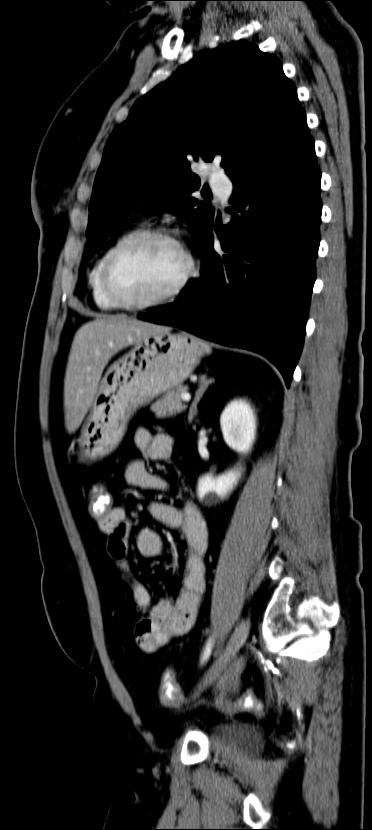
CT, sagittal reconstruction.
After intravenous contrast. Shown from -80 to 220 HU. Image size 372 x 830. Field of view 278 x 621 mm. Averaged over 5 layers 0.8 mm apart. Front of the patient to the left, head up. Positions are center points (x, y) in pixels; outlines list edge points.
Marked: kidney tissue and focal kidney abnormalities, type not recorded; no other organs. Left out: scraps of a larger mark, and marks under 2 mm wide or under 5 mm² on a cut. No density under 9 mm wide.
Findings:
Left kidney tissue: in two parts, outline (237, 463) (240, 463) (245, 470) (241, 473) (241, 475) (239, 477) (239, 483) (236, 485) (230, 494) (224, 500) (212, 491) (208, 492) (204, 496) (203, 500) (202, 501) (199, 500) (197, 492) (199, 481) (202, 477) (217, 477) (220, 474) (231, 470) and outline (233, 400) (246, 400) (254, 411) (257, 428) (255, 432) (255, 439) (248, 455) (244, 456) (236, 453) (229, 447) (224, 439) (222, 429) (220, 426) (223, 410).
[{"finding": "lesion", "kidney": "left", "site": "lower third", "size": "1.3 x 1.1 cm", "density": "attenuation near 10 HU, hypodense to the adjacent parenchyma (175 HU)", "location": "center (212, 498)"}]